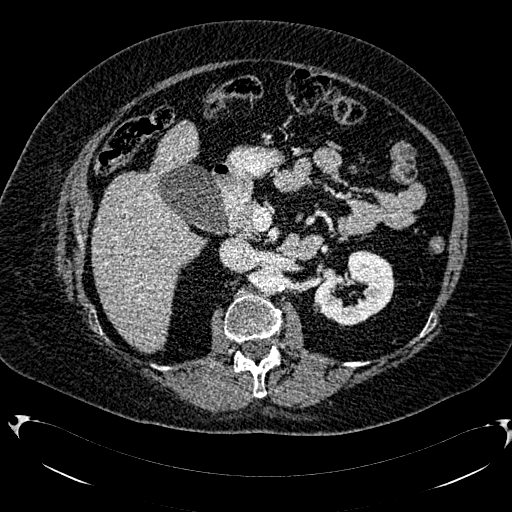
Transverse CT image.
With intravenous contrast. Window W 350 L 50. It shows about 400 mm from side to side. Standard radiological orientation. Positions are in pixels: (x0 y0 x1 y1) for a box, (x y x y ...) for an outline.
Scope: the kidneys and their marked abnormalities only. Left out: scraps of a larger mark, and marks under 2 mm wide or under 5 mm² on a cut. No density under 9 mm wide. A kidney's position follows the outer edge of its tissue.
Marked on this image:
No right kidney on this image. Left kidney tissue: outline (360 251 374 253 375 255 381 257 382 259 388 262 390 268 392 269 393 275 392 297 390 298 387 305 376 314 368 317 365 321 352 325 339 324 337 321 333 320 331 317 324 315 321 312 321 305 319 303 314 303 315 293 320 285 323 284 326 280 332 278 333 276 340 276 343 279 343 282 335 288 333 295 338 300 340 300 345 307 356 306 358 304 358 300 364 300 366 285 357 282 352 278 351 270 349 269 348 265 349 257 352 253).
| Finding | Site and notes | Size | Density | Location |
|---|---|---|---|---|
| lesion, left kidney | medial part | 8 by 6 mm | - | (313 302 323 313) |